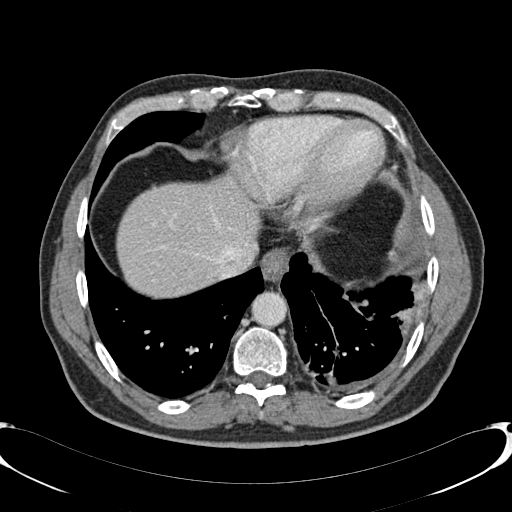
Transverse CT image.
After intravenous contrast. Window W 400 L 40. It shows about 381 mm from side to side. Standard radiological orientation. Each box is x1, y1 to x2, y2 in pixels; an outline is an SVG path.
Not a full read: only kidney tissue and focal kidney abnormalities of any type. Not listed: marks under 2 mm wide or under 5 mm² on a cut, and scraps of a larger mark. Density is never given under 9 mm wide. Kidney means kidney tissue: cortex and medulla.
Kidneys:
No kidney is on this slice, which lies roughly 8 cm above the level of the kidneys.